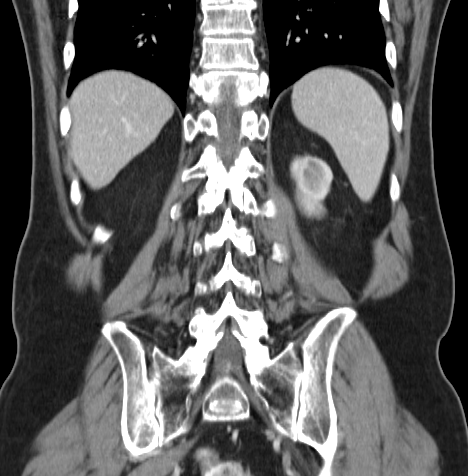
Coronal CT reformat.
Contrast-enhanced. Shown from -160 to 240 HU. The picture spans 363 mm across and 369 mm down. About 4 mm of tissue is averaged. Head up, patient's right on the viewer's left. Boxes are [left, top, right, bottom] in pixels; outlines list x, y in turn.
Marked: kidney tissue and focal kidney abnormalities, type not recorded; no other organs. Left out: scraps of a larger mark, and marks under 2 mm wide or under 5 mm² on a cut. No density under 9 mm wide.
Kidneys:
The right kidney is not seen on this cut. Left kidney [289, 155, 335, 219].
The left kidney shows no marked focal abnormality here.